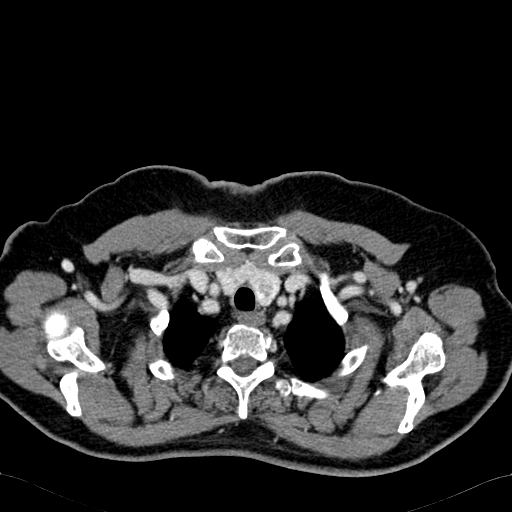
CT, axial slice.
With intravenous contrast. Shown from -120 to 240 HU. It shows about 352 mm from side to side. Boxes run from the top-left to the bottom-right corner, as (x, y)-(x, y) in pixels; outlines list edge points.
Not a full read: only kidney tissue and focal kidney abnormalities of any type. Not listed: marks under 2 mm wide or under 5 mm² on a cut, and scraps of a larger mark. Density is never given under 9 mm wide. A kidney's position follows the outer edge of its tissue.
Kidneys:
The slice lies above the level of the kidney, by about 24 cm; no kidney tissue is cut.